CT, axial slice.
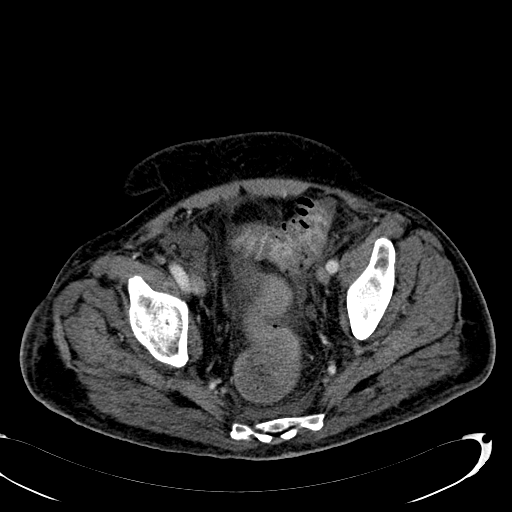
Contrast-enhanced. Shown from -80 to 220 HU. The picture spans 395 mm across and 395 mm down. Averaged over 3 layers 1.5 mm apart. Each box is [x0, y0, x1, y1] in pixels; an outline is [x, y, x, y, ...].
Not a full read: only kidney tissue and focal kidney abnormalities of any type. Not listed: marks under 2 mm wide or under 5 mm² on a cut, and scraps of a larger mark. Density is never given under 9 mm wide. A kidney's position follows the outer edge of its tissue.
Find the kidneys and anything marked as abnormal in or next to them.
The slice lies below the level of the kidneys, by about 9 cm; no kidney tissue is cut.